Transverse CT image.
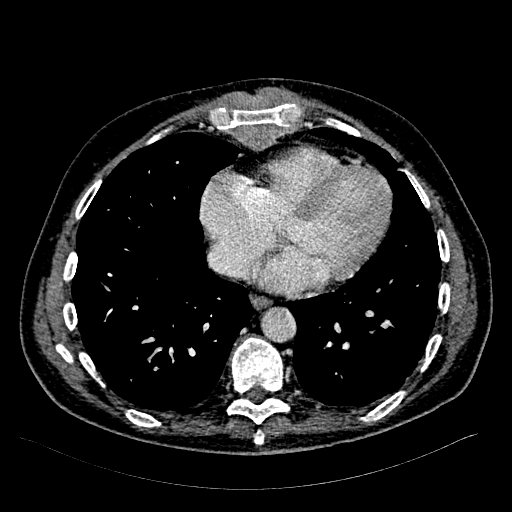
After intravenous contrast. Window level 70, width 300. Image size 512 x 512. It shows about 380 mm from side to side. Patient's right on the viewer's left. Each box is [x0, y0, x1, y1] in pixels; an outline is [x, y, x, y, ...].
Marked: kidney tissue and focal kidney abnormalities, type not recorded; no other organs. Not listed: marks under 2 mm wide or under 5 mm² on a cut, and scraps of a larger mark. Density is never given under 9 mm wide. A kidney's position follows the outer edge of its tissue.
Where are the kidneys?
The slice lies above the level of the kidneys, by about 9 cm; no kidney tissue is cut.
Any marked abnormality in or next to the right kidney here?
No.
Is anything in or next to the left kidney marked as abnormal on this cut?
No.